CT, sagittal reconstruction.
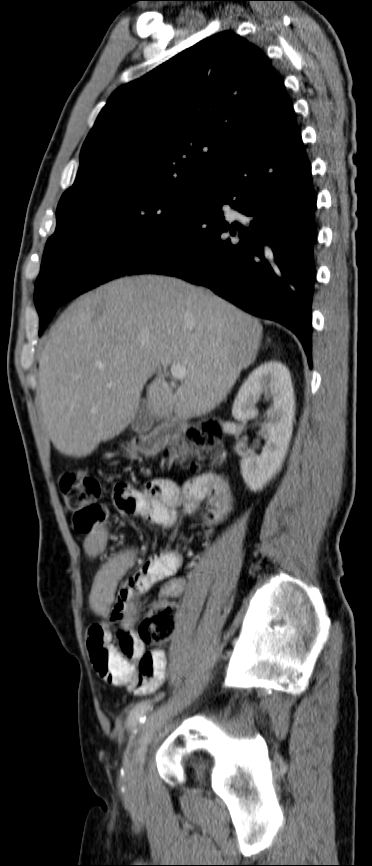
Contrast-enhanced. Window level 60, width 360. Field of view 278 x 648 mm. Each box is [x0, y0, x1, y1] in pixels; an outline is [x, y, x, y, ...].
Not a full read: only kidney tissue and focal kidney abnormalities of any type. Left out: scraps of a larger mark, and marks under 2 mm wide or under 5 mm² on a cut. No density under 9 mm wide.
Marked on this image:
Right kidney tissue: [230, 358, 297, 493].
The right kidney shows no marked lesion here.